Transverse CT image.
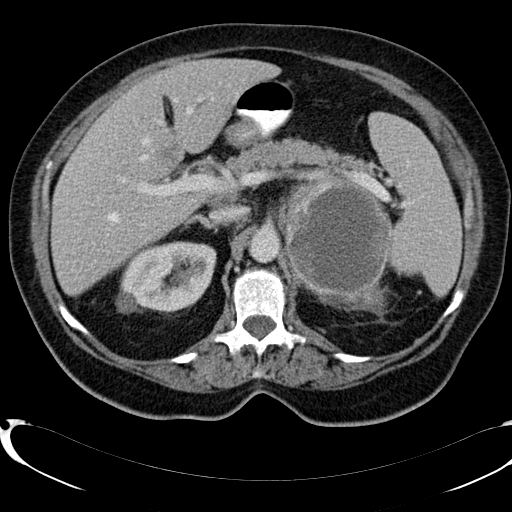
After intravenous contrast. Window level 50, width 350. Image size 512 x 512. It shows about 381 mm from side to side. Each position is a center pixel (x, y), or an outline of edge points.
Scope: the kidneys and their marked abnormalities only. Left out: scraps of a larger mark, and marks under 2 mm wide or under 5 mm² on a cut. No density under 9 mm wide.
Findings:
Right kidney tissue: outline (176, 242) (196, 243) (197, 245) (206, 245) (214, 249) (216, 252) (216, 263) (210, 284) (208, 285) (207, 289) (204, 291) (202, 296) (194, 304) (186, 306) (185, 308) (174, 310) (173, 312) (163, 312) (162, 310) (152, 308) (142, 308) (131, 293) (126, 291) (124, 292) (122, 290) (122, 280) (124, 279) (124, 274) (126, 269) (128, 268) (129, 263) (142, 251) (152, 249) (153, 247) (168, 245) (169, 243), cut through its upper third. No left kidney tissue is outlined on this cut, only the mass.
[{"finding": "focal lesion", "kidney": "right", "site": "posterolateral part", "size": "17 x 15 mm", "density": "attenuation near 30 HU, hypodense to the adjacent parenchyma (125 HU)", "location": "center (127, 301)"},
{"finding": "mass next to the left kidney", "size": "87 x 74 mm", "density": "attenuation near 30 HU", "notes": "more likely adrenal than renal", "location": "outline (324, 179) (337, 179) (345, 181) (365, 192) (374, 200) (386, 224) (386, 248) (383, 253) (383, 260) (379, 267) (376, 277) (366, 285) (344, 295) (326, 295) (317, 293) (297, 272) (292, 262) (288, 248) (288, 215) (295, 196) (302, 188) (310, 183)"}]